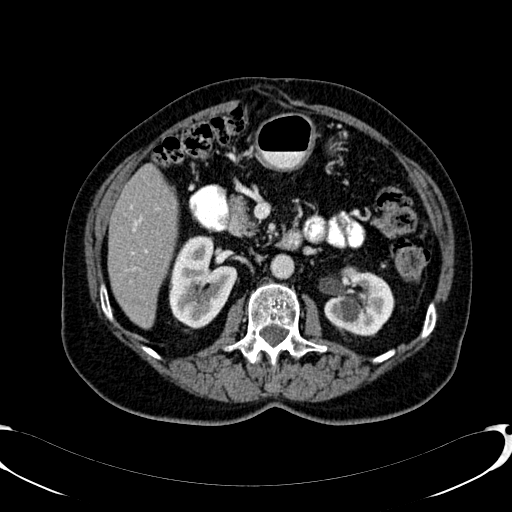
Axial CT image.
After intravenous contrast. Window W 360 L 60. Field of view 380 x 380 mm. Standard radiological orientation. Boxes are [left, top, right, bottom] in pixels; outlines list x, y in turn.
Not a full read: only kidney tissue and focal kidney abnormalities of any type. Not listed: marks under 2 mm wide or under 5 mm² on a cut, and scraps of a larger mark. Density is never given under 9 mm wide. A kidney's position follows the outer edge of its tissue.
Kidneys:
Right kidney [168, 235, 239, 330]. Left kidney tissue: outline [346, 268, 353, 268, 359, 272, 369, 272, 379, 276, 388, 284, 389, 289, 392, 292, 392, 295, 394, 297, 394, 307, 392, 313, 389, 316, 387, 322, 381, 327, 381, 329, 376, 334, 358, 335, 350, 333, 347, 330, 342, 330, 339, 327, 335, 326, 326, 317, 326, 303, 330, 299, 336, 298, 337, 296, 345, 296, 345, 300, 341, 303, 341, 304, 343, 307, 343, 319, 347, 323, 355, 322, 359, 318, 359, 315, 362, 310, 364, 309, 366, 300, 368, 299, 368, 295, 359, 286, 342, 282, 341, 274, 342, 271], cut through its middle third.
Lesion of the left kidney, medial part, 20 by 16 mm, at [340, 295, 363, 324]; attenuation near 10 HU, close to water in density.